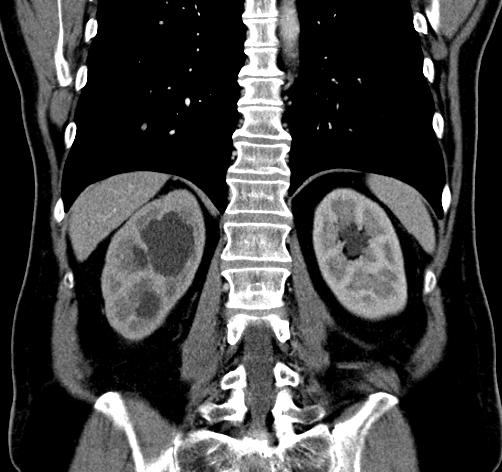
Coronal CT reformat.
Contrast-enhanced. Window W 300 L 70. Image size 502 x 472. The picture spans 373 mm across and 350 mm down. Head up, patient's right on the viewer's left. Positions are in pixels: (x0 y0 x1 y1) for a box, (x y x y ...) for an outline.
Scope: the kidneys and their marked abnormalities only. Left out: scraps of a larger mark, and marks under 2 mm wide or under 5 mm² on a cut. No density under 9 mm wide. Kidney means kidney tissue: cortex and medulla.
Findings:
Right kidney tissue: outline (173 190 188 190 192 193 200 206 202 217 205 223 205 243 202 256 191 283 178 302 168 313 164 321 146 338 141 340 130 340 127 339 112 326 105 314 105 298 103 296 101 288 101 278 106 260 107 249 114 236 129 220 136 210 143 207 154 199). Left kidney tissue: outline (336 189 351 189 372 200 382 208 392 223 396 231 402 254 404 257 405 274 408 286 406 305 404 309 399 313 385 316 379 319 368 319 356 315 346 309 340 303 324 280 317 262 313 245 313 222 317 206 331 191).
No focal abnormality is marked in either kidney on this image.